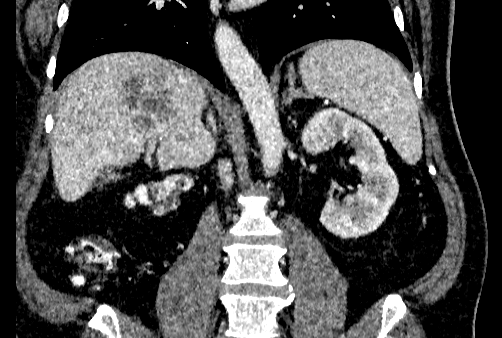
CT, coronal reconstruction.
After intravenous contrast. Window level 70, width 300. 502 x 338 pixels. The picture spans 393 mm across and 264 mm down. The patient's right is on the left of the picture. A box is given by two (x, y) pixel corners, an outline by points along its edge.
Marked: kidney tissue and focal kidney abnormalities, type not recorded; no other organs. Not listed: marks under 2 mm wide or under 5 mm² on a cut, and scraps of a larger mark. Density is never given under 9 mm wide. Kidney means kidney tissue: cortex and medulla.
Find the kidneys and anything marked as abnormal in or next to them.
There is no right kidney. The left renal parenchyma is at (302, 107)-(401, 239).
The left kidney shows no marked focal lesion here.